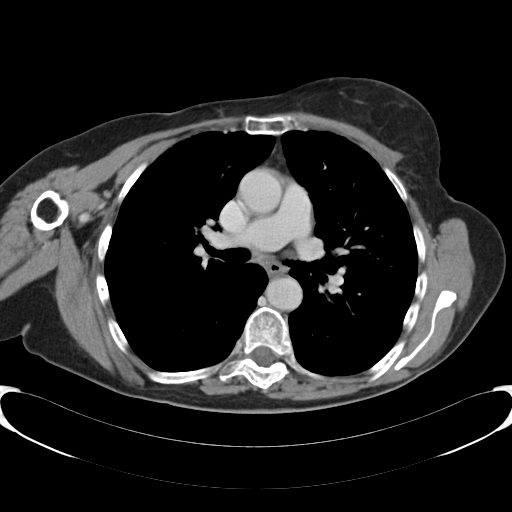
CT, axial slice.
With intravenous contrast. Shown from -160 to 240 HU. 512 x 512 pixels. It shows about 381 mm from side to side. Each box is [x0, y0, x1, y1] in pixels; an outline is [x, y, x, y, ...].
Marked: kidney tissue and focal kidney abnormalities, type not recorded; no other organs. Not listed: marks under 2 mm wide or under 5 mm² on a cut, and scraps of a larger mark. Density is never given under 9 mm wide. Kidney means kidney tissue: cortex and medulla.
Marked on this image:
No kidney is on this slice, which lies about 11 cm above the level of the kidneys.